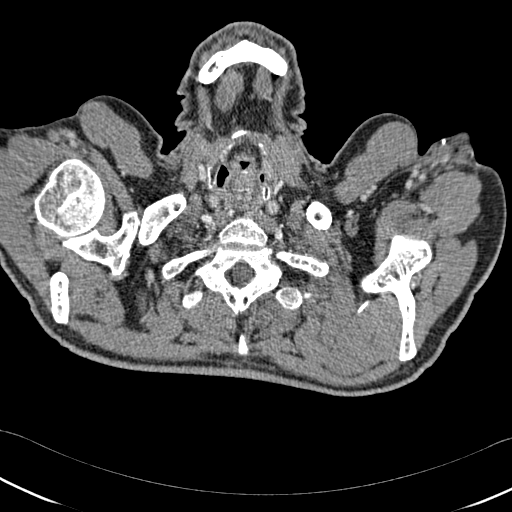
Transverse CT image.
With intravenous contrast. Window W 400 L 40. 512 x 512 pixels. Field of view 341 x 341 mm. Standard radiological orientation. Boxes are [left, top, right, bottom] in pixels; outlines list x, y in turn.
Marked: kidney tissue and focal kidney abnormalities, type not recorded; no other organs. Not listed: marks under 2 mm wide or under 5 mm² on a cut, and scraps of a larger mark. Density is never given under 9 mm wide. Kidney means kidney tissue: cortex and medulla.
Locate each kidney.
This slice is roughly 26 cm above the level of the kidneys and shows no kidney.
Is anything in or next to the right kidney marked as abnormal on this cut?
No.
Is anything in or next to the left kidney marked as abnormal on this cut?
No.